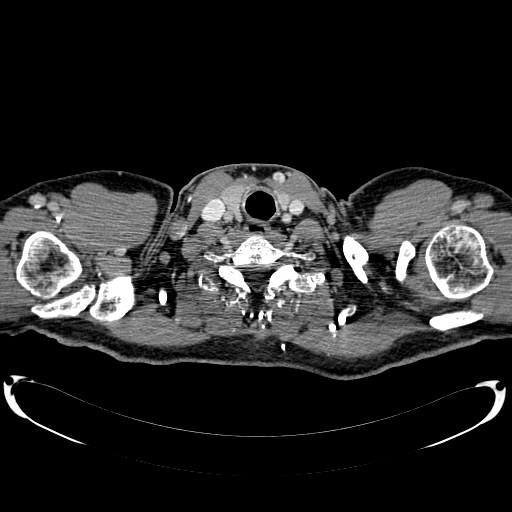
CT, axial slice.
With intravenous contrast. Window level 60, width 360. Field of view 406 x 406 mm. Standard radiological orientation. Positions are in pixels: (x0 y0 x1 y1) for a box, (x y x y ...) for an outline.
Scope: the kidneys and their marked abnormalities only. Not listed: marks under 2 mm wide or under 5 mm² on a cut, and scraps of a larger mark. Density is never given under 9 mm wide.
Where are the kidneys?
The slice lies above the level of the kidneys, by about 31 cm; no kidney tissue is cut.
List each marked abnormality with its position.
None.